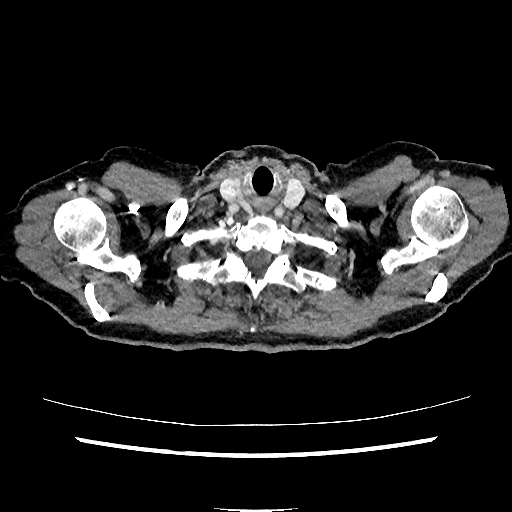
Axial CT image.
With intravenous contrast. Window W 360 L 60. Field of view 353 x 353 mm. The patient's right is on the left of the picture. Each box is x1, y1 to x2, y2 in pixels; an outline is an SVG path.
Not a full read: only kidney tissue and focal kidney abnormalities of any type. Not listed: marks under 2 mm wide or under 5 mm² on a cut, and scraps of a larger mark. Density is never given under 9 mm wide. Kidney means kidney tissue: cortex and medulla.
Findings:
This slice is about 25 cm above the level of the kidneys and shows no kidney.